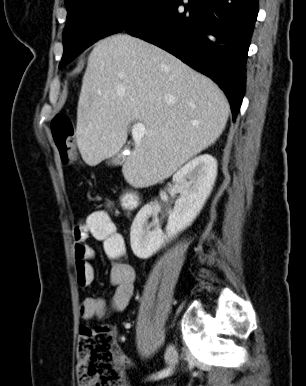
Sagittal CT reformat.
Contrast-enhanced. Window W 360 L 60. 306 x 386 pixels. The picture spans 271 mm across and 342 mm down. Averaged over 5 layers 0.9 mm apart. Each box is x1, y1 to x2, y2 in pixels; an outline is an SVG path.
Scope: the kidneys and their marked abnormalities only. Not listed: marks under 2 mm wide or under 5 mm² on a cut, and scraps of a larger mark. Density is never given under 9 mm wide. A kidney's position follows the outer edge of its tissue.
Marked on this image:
The right renal parenchyma is at x1=128 y1=151 x2=219 y2=261.
No focal abnormality is marked in the right kidney on this image.